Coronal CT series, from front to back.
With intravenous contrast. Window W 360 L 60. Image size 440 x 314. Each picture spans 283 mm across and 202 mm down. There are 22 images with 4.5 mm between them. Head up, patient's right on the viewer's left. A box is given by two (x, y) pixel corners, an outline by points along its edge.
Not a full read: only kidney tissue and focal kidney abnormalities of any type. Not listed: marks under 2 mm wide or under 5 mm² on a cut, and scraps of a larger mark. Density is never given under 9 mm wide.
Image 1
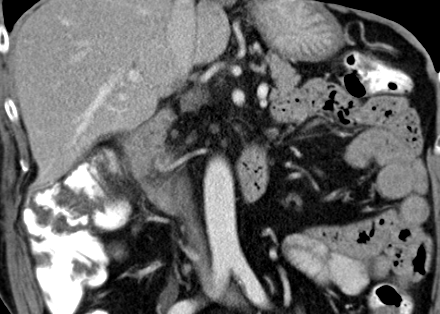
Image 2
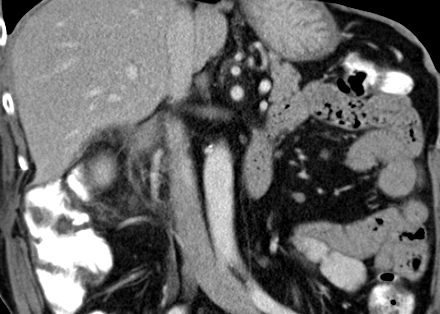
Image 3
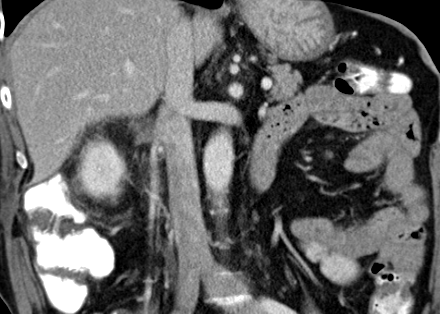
The right kidney comes into view on image 2.
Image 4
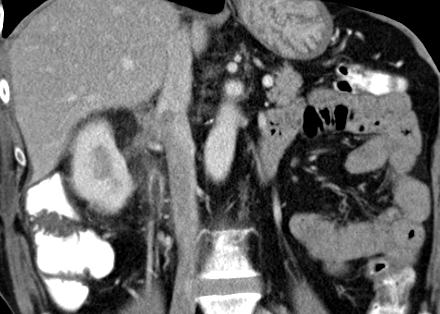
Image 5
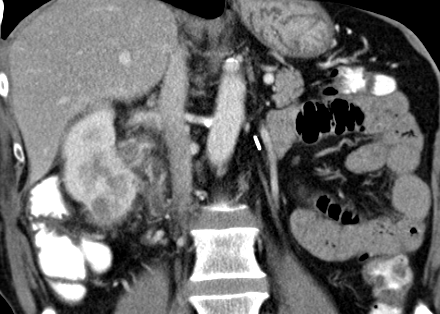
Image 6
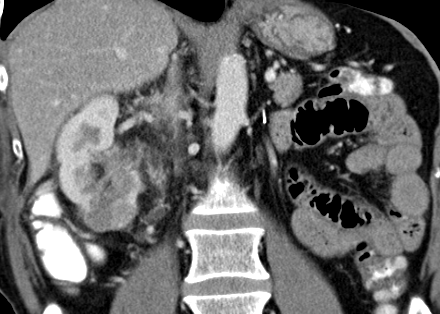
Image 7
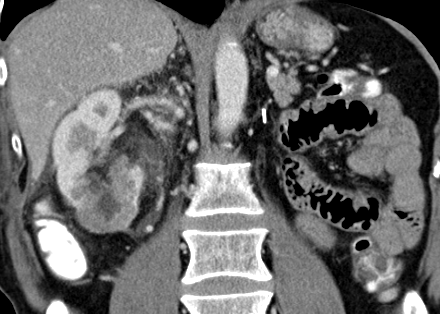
Image 4: right kidney (69, 121)-(132, 213). A lesion on the right continues beyond image 7.
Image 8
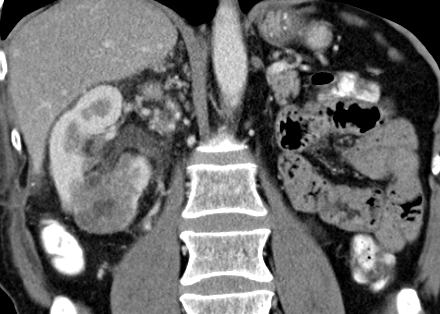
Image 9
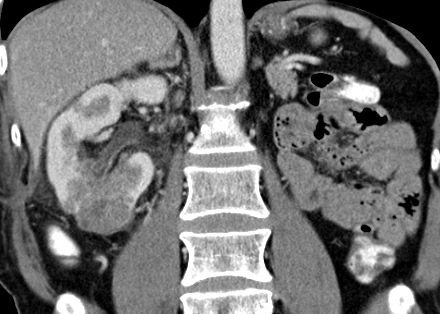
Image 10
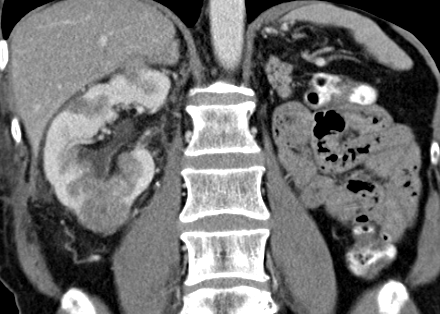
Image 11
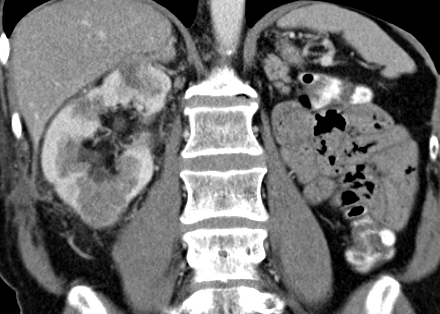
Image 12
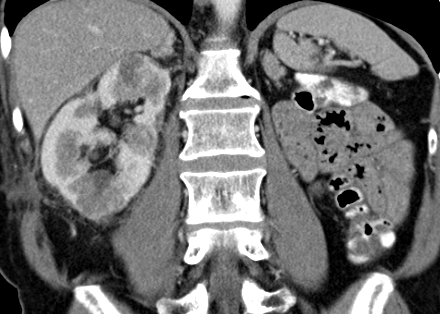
The right kidney shows a lesion that goes on past image 12.
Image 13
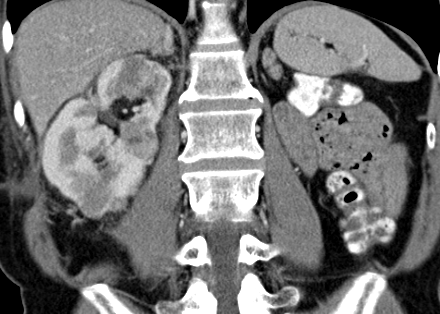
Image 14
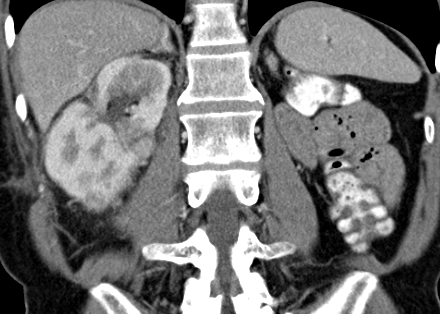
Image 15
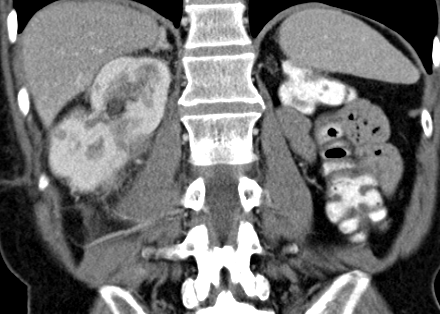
On image 13, right kidney outline (125, 57) (129, 58) (126, 61) (125, 64) (130, 69) (135, 68) (143, 63) (143, 62) (138, 57) (146, 57) (157, 62) (169, 73) (172, 78) (172, 85) (168, 91) (167, 104) (156, 124) (157, 136) (152, 135) (154, 133) (150, 130) (147, 125) (143, 123) (142, 120) (131, 120) (141, 109) (144, 101) (142, 98) (115, 100) (109, 106) (108, 109) (103, 111) (97, 117) (97, 119) (102, 124) (111, 128) (118, 137) (121, 135) (120, 140) (129, 147) (130, 150) (138, 157) (149, 159) (140, 169) (140, 178) (127, 199) (111, 196) (111, 190) (107, 188) (109, 181) (111, 180) (110, 179) (98, 176) (90, 176) (82, 178) (80, 181) (72, 185) (77, 188) (78, 192) (85, 190) (80, 198) (81, 204) (78, 204) (63, 193) (47, 178) (42, 164) (42, 149) (44, 142) (47, 133) (56, 117) (71, 100) (76, 97) (84, 97) (95, 94) (98, 90) (98, 81) (103, 71) (112, 62). Lesion of the right kidney, anterior upper third, 18 x 14 mm, seen from image 10 to 13; on image 11 it is at (118, 58)-(142, 89); mean about 40 HU, lower than the kidney tissue beside it (about 110 HU). 56 x 44 mm lesion of the right kidney, reaching from the middle third down to the lower third, on images 4 to 14, widest on image 9 at outline (122, 154) (127, 154) (130, 159) (130, 162) (140, 166) (143, 170) (140, 183) (138, 185) (138, 190) (131, 194) (133, 199) (132, 204) (129, 206) (133, 209) (133, 214) (130, 221) (124, 225) (122, 230) (110, 235) (102, 235) (82, 230) (77, 223) (74, 214) (71, 212) (66, 212) (63, 208) (68, 200) (68, 196) (73, 196) (75, 194) (73, 191) (69, 190) (69, 184) (74, 181) (86, 181) (91, 185) (98, 185) (102, 184) (110, 178) (115, 177) (116, 176) (113, 174) (113, 171) (115, 170) (118, 160); about 70 HU inside, lower than the kidney tissue beside it (about 155 HU). Another lesion on the right continues beyond image 15.
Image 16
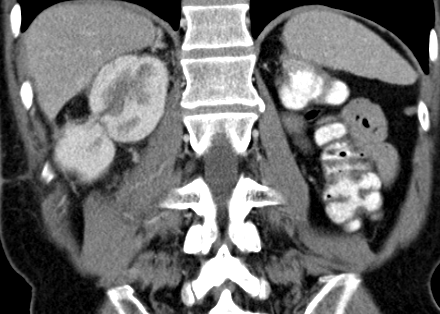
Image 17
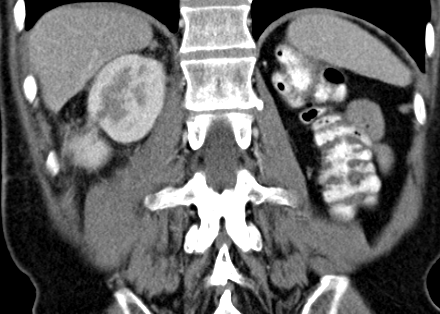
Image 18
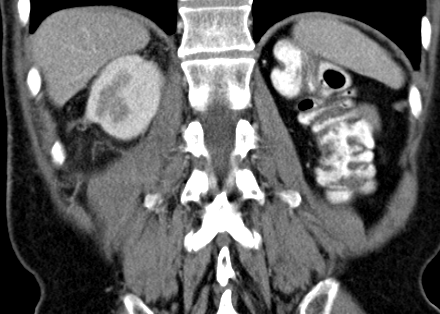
30 x 20 mm lesion of the right kidney, medial middle third, on images 11 to 16, widest on image 13 at (119, 118)-(159, 159); about 80 HU inside, lower than the kidney tissue beside it (about 145 HU). The right kidney has a lesion of 11 x 7 mm, posterolateral middle third, seen from image 15 to 16; on image 15 it is at (49, 126)-(66, 141).
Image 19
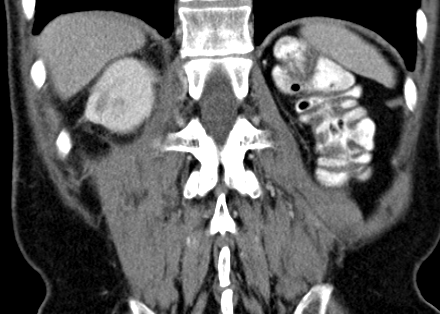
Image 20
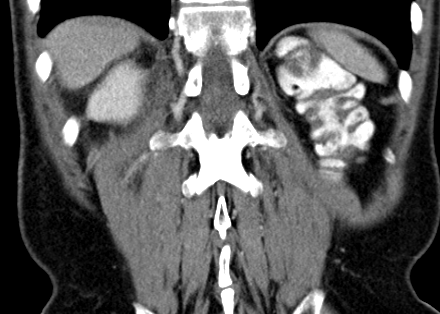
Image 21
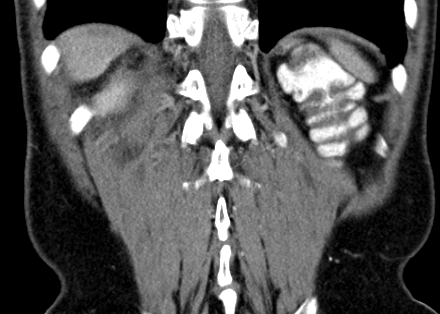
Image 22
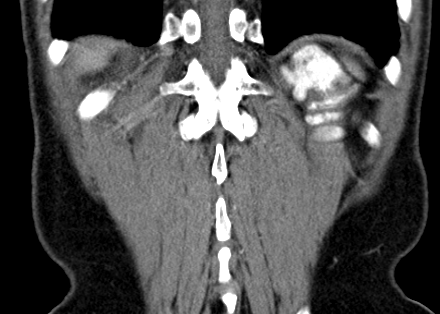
On image 21, right kidney (94, 76)-(129, 113). Images 19 to 22: no lesion recorded. Right kidney: last seen on image 21.
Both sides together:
The right kidney measures about 11.5 cm from pole to pole (tissue volume about 200 mL), with four marked lesions seen on these images.
The left kidney is absent.